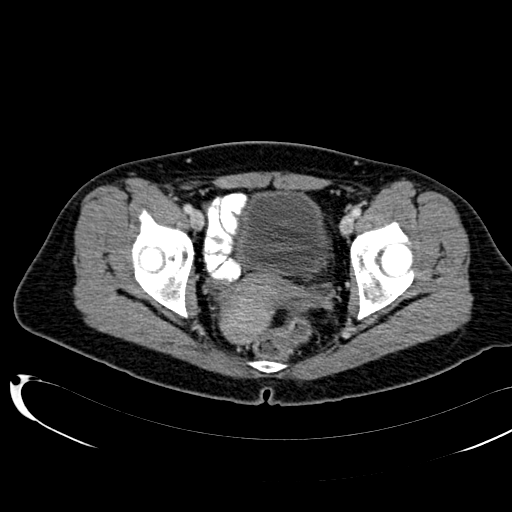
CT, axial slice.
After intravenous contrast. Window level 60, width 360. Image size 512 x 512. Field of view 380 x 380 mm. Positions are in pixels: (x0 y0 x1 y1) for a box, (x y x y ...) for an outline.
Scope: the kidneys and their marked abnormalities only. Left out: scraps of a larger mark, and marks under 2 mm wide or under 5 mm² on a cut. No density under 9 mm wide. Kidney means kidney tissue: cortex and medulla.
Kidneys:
No kidney is on this slice, which lies about 15 cm below the level of the kidneys.